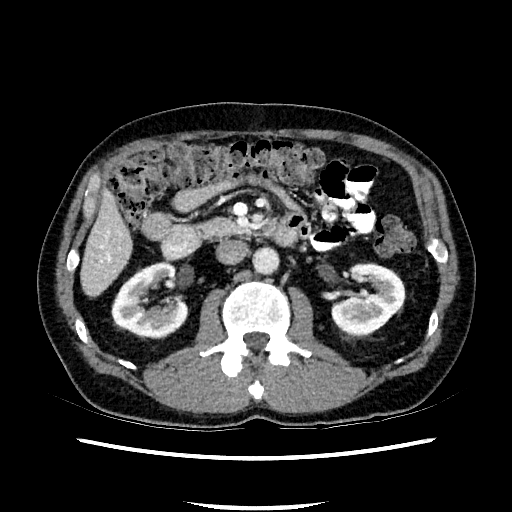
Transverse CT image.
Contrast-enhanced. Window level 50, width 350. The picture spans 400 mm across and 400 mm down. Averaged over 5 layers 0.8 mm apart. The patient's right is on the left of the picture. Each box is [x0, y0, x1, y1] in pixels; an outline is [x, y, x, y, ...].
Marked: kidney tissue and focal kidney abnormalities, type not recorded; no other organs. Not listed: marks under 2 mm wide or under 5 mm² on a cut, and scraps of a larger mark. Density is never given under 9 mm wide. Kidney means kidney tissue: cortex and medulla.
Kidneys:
Right kidney tissue: outline [162, 263, 173, 266, 175, 278, 167, 277, 164, 280, 161, 280, 160, 282, 149, 285, 145, 294, 143, 294, 140, 297, 138, 305, 142, 308, 145, 308, 148, 311, 151, 308, 165, 307, 166, 305, 170, 305, 170, 303, 184, 303, 187, 307, 186, 320, 177, 330, 175, 330, 173, 333, 166, 335, 163, 338, 142, 337, 141, 335, 134, 334, 131, 330, 120, 328, 117, 324, 115, 324, 114, 318, 112, 316, 112, 309, 115, 298, 118, 295, 120, 289, 129, 279, 137, 273, 139, 273, 140, 271, 149, 268, 152, 265], cut through its interpolar region. Left kidney tissue: outline [360, 264, 376, 264, 392, 270, 401, 279, 404, 287, 405, 299, 401, 310, 393, 316, 391, 316, 387, 323, 381, 326, 379, 329, 377, 329, 375, 332, 367, 335, 352, 335, 344, 332, 335, 324, 333, 320, 332, 310, 334, 305, 346, 301, 349, 298, 365, 298, 369, 294, 374, 294, 378, 291, 370, 281, 372, 280, 370, 278, 367, 278, 366, 276, 362, 275, 351, 274, 351, 269, 353, 266], cut through its interpolar region.
No abnormality is recorded in either kidney on this cut.